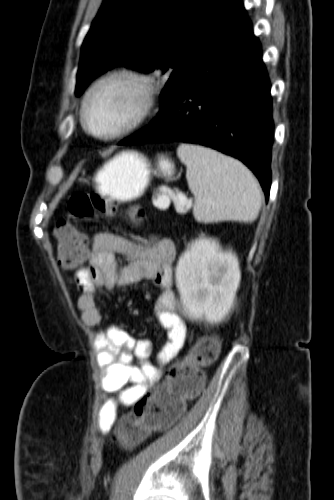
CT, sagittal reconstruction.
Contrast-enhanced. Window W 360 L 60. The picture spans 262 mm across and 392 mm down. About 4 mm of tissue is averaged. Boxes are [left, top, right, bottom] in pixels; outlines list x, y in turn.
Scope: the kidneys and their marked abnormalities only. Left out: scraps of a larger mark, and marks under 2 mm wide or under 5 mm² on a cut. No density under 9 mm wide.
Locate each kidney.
Left kidney tissue: outline [200, 237, 214, 239, 223, 250, 232, 251, 239, 259, 240, 263, 241, 279, 240, 286, 236, 295, 235, 304, 227, 317, 218, 324, 208, 324, 203, 320, 191, 320, 187, 317, 181, 305, 180, 293, 176, 286, 177, 262, 190, 243].
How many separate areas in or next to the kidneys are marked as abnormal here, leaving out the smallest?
None.
No focal abnormality is recorded in the left kidney on this cut.